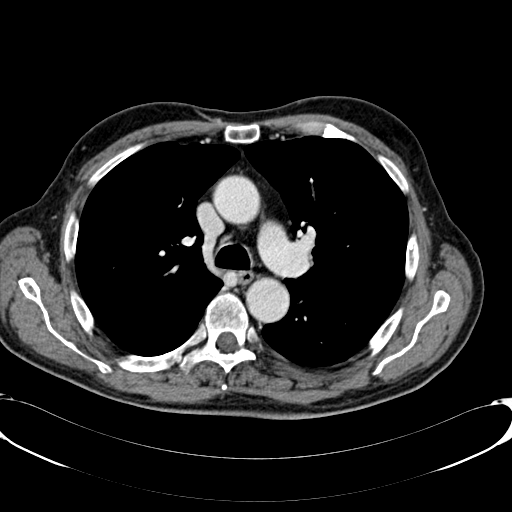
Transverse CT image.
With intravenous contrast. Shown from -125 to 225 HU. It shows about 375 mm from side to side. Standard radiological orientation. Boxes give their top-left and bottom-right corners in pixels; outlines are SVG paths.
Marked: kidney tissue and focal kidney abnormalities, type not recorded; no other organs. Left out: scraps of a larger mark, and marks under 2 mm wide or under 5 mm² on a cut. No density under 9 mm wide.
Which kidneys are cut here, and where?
This slice is roughly 18 cm above the level of the kidneys and shows no kidney.
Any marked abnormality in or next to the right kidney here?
No.
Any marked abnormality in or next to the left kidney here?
No.